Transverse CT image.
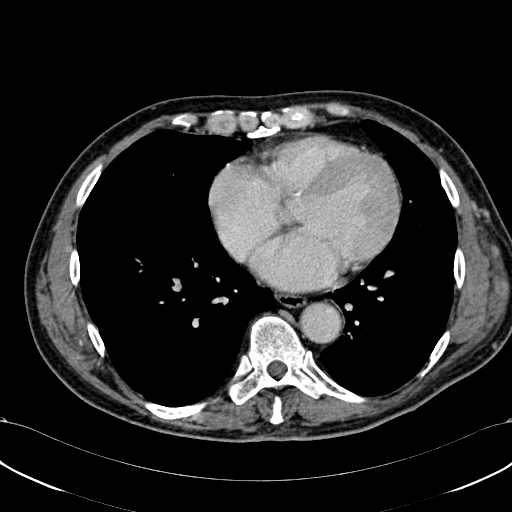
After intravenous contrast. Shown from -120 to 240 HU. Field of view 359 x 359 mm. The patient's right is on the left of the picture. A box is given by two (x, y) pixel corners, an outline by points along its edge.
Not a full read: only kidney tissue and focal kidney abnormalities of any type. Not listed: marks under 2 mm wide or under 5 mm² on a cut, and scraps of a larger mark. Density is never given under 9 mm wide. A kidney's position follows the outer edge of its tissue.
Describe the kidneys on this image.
No kidney is on this slice, which lies roughly 11 cm above the level of the kidneys.